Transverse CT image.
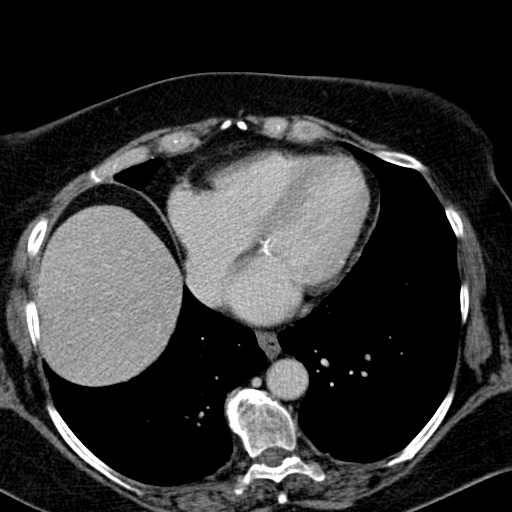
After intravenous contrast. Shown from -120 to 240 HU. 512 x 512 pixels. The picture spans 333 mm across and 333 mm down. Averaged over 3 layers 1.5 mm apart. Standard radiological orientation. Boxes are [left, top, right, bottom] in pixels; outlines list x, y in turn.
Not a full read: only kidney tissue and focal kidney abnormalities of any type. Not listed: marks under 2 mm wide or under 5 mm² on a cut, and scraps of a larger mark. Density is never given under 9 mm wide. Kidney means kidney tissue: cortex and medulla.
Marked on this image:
The slice lies above the level of the kidneys, by roughly 8 cm; no kidney tissue is cut.